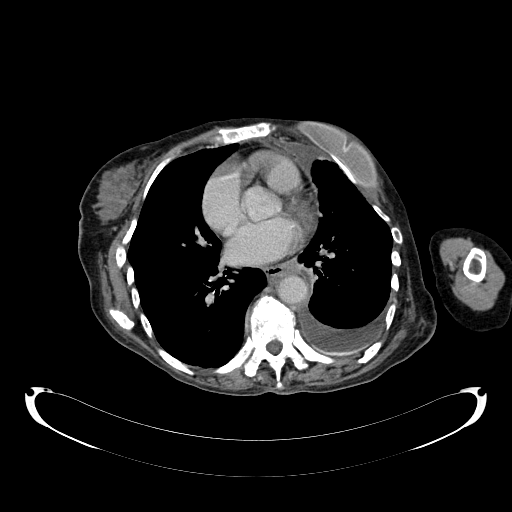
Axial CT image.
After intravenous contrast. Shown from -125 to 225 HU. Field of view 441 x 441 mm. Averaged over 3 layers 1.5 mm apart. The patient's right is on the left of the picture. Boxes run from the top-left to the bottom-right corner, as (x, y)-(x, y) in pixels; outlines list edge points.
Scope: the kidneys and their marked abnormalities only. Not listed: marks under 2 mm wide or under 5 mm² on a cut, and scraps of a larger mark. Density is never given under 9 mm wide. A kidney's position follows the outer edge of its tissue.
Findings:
No kidney is on this slice, which lies roughly 8 cm above the level of the kidneys.